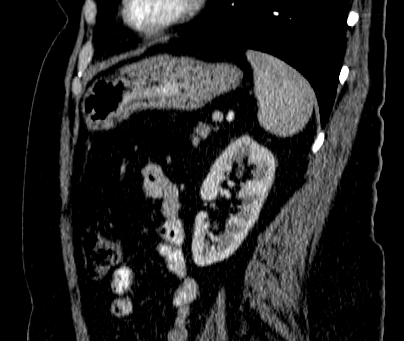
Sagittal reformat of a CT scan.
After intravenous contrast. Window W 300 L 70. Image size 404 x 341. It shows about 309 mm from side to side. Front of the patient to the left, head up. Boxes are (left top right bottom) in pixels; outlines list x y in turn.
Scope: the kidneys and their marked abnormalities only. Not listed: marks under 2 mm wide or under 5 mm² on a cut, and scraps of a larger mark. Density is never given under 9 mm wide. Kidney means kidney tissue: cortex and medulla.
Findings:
Left kidney tissue: outline (243 135 249 135 260 145 268 147 272 151 277 161 272 186 264 199 263 206 253 227 248 232 248 235 234 253 226 259 223 259 217 263 208 266 198 266 192 258 192 243 195 232 195 218 198 212 206 212 205 218 209 227 204 236 210 241 217 243 221 240 222 234 225 233 228 228 227 218 232 214 236 213 241 205 241 201 239 198 239 192 242 187 241 184 251 180 253 177 251 173 255 166 247 164 250 160 250 158 247 155 246 155 242 159 237 159 232 162 231 166 227 171 226 176 223 179 222 186 218 188 217 196 211 202 204 202 200 196 202 185 207 179 206 177 215 159 228 146 229 143).
No lesion is recorded in the left kidney on this cut.